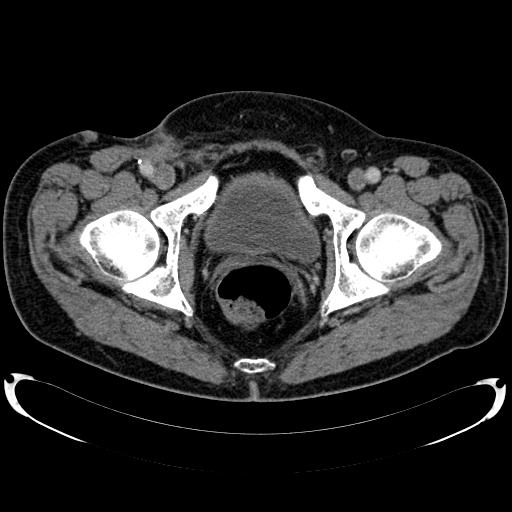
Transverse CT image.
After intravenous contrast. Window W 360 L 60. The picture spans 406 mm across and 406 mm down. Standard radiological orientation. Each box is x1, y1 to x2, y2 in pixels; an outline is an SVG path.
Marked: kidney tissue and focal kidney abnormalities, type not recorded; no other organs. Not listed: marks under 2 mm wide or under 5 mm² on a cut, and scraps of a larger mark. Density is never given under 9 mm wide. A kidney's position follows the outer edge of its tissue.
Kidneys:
No kidney is on this slice, which lies roughly 18 cm below the level of the kidneys.